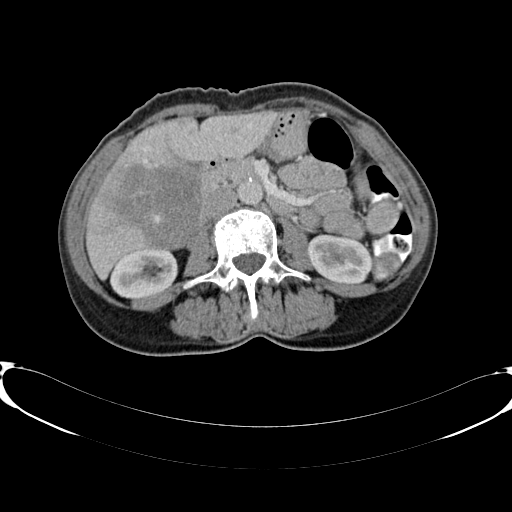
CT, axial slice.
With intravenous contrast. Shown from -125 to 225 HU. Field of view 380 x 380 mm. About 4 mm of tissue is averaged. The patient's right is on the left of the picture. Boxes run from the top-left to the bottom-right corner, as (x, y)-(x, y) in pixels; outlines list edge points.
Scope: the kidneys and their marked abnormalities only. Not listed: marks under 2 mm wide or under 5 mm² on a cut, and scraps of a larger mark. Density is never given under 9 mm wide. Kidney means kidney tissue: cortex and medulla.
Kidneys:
The right renal parenchyma is at (108, 249)-(180, 301); the slice crosses its lower third. Left kidney (307, 233)-(374, 286); the slice crosses its lower third.
No focal abnormality is marked in either kidney on this image.